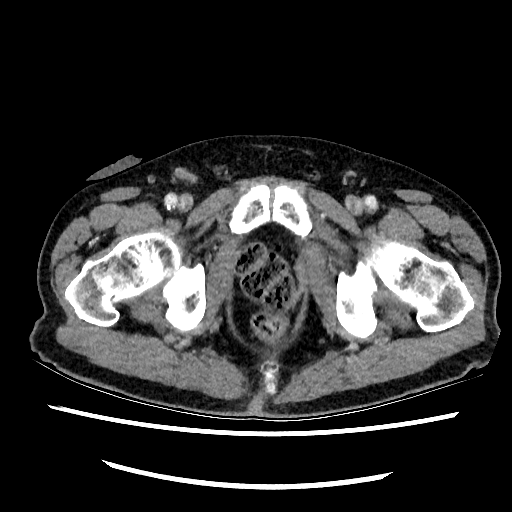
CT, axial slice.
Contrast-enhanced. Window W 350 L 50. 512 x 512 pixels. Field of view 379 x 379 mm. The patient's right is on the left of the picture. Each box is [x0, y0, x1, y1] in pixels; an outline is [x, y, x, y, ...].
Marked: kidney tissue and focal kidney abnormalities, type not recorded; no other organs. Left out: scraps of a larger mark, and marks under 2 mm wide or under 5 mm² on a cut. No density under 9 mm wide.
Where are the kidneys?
No kidney is on this slice, which lies roughly 20 cm below the level of the kidneys.
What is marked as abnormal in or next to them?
None.